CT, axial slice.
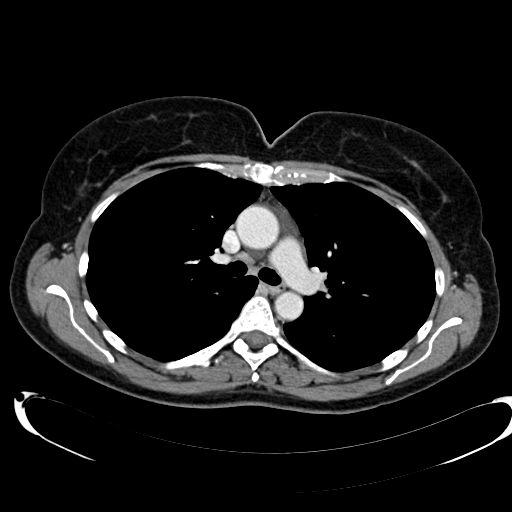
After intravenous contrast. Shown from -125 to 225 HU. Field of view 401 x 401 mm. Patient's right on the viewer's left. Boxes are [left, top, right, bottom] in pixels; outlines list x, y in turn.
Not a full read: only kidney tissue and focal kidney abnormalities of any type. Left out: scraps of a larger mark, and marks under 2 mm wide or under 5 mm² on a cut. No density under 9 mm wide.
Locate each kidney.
This slice is about 18 cm above the level of the kidneys and shows no kidney.
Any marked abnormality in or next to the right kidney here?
No.
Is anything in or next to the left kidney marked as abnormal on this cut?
No.